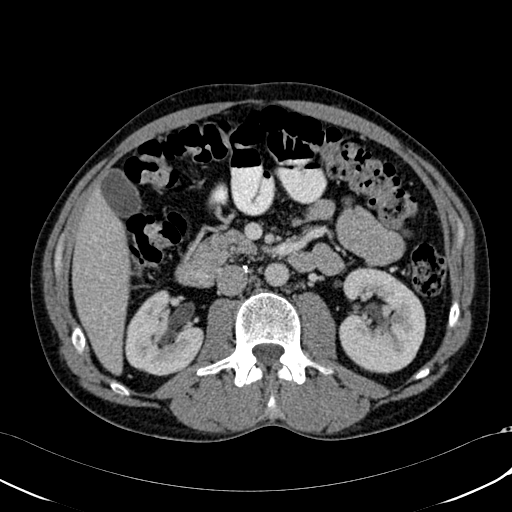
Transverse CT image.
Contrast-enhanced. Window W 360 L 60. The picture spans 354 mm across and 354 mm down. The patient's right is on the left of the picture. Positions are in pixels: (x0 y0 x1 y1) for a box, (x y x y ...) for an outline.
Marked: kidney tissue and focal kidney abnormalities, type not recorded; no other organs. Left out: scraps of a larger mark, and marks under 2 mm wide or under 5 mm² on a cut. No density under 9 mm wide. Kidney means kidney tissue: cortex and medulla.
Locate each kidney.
The right renal parenchyma is at (125 290 205 377), cut through its interpolar region. Left kidney (338 267 428 374); the slice crosses its interpolar region.
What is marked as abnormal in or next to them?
No focal abnormality is recorded in either kidney on this cut.